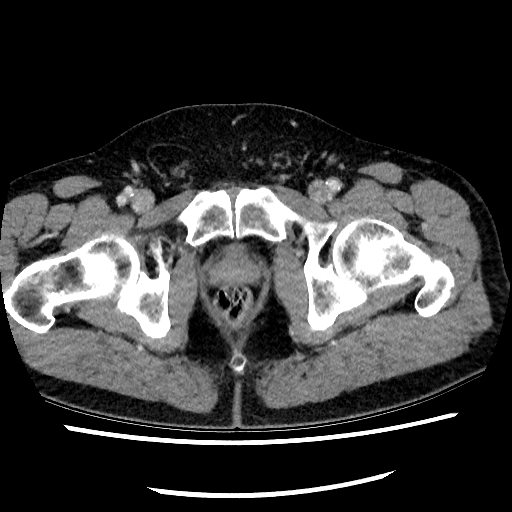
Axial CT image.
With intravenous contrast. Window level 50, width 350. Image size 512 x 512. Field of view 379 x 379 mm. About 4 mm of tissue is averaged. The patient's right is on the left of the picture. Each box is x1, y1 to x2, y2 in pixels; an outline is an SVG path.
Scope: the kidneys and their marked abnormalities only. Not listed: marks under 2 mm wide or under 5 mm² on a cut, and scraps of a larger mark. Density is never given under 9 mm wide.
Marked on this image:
No kidney is on this slice, which lies roughly 20 cm below the level of the kidneys.